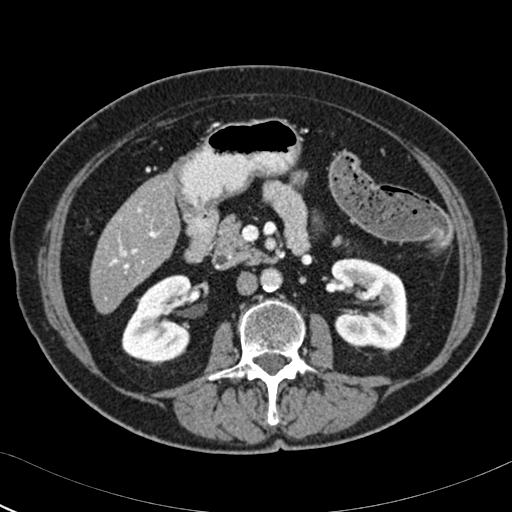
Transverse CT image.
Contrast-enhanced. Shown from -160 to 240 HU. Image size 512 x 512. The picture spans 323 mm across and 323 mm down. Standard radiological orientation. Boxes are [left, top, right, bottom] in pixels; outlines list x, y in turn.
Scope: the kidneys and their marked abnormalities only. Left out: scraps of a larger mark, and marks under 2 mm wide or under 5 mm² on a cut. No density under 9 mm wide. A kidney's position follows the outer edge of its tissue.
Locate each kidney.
Right kidney tissue: outline [175, 275, 185, 276, 189, 280, 189, 289, 184, 295, 173, 297, 169, 300, 163, 308, 164, 313, 158, 317, 158, 321, 161, 325, 165, 322, 172, 322, 188, 332, 188, 344, 178, 355, 166, 360, 144, 359, 130, 354, 124, 348, 122, 348, 123, 333, 124, 331, 126, 331, 127, 326, 134, 313, 139, 308, 141, 299, 154, 285, 165, 278, 170, 278, 171, 276]; the slice crosses its mid portion. Left kidney tissue: outline [345, 259, 358, 259, 380, 266, 395, 274, 402, 282, 404, 287, 404, 293, 406, 295, 406, 329, 402, 343, 401, 342, 395, 348, 384, 349, 370, 344, 365, 346, 350, 344, 338, 335, 336, 320, 340, 316, 349, 314, 357, 318, 365, 318, 369, 316, 369, 312, 378, 315, 379, 317, 384, 317, 384, 312, 388, 307, 387, 305, 387, 306, 381, 302, 380, 296, 378, 294, 356, 283, 355, 283, 354, 286, 350, 287, 342, 281, 335, 278, 332, 273, 334, 265, 337, 262]; the slice crosses its mid portion.
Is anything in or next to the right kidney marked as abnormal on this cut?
No. No focal abnormality is recorded in the right kidney on this cut.
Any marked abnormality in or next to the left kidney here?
No. No focal abnormality is marked in the left kidney on this image.